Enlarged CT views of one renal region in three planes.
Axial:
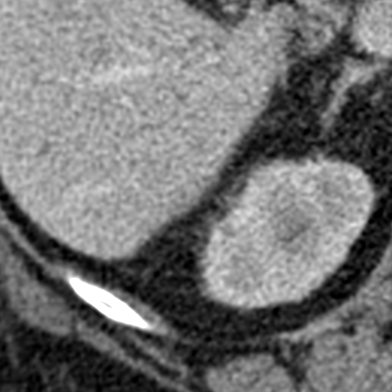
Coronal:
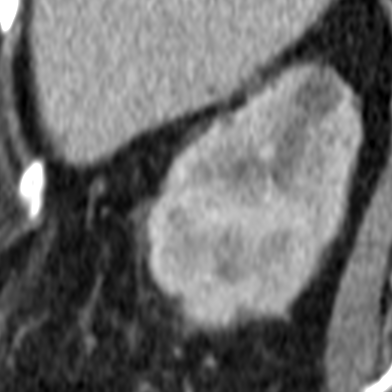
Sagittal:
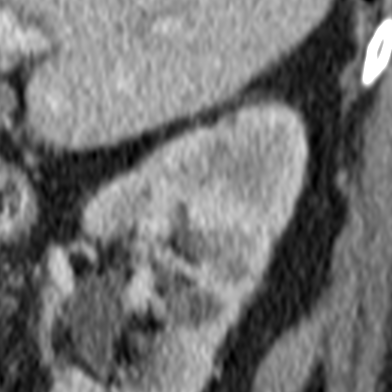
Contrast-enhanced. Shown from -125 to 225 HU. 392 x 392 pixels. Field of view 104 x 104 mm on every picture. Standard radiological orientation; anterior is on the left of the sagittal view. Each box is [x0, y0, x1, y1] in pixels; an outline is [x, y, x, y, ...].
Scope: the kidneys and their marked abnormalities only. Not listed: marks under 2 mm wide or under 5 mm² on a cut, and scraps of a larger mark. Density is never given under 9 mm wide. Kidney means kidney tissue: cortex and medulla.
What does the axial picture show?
Right kidney tissue: outline [318, 157, 325, 157, 328, 160, 340, 160, 343, 163, 349, 163, 352, 169, 358, 169, 365, 176, 365, 182, 371, 185, 371, 191, 374, 194, 371, 213, 365, 217, 362, 231, 350, 241, 343, 263, 334, 269, 312, 293, 297, 302, 276, 302, 264, 308, 236, 308, 233, 305, 224, 305, 212, 299, 205, 286, 205, 243, 208, 239, 208, 227, 213, 220, 223, 215, 226, 201, 235, 197, 254, 169, 260, 169, 269, 160, 314, 160]; the slice crosses its upper third.
Focal abnormality of the right kidney, at [218, 221, 237, 240]; under 5 mm on this cut.
Focal abnormality of the right kidney, at [372, 183, 390, 198]; only its edge is cut here.
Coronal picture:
Right kidney tissue: outline [296, 61, 327, 62, 334, 72, 342, 76, 356, 97, 361, 124, 361, 139, 356, 155, 355, 169, 349, 180, 343, 217, 321, 262, 309, 276, 300, 294, 276, 318, 258, 321, 250, 316, 243, 315, 238, 319, 235, 326, 225, 332, 215, 332, 206, 327, 198, 327, 189, 320, 178, 300, 163, 285, 149, 262, 146, 243, 149, 238, 148, 232, 154, 216, 157, 197, 178, 153, 196, 139, 213, 118, 219, 119, 224, 128, 233, 127, 234, 120, 229, 117, 229, 113, 242, 105, 248, 96, 261, 93, 274, 73].
- Right renal focal abnormality, at [130, 200, 158, 244]; only its edge is cut here.
- Focal abnormality of the right kidney, 6 x 5 mm, at [211, 257, 239, 280].
- Focal abnormality of the right kidney, at [219, 116, 237, 131]; smaller than 5 mm in this plane.
- Focal abnormality of the right kidney, upper third, 8 x 6 mm, at [241, 72, 272, 97].
- 13 x 13 mm focal abnormality of the right kidney, upper third, at [292, 67, 345, 120].
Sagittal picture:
Right kidney tissue: outline [255, 102, 277, 102, 296, 110, 305, 126, 308, 140, 308, 171, 302, 188, 296, 194, 296, 205, 292, 215, 281, 227, 272, 244, 269, 260, 262, 275, 242, 312, 234, 321, 228, 338, 219, 344, 214, 351, 217, 364, 214, 374, 202, 391, 140, 391, 142, 390, 142, 380, 137, 377, 131, 380, 131, 385, 137, 391, 51, 391, 54, 385, 59, 382, 111, 382, 117, 372, 142, 358, 148, 339, 161, 318, 156, 304, 161, 283, 177, 270, 189, 265, 193, 260, 192, 245, 181, 220, 165, 240, 159, 242, 145, 241, 134, 232, 126, 235, 100, 236, 90, 227, 85, 218, 93, 198, 116, 175, 127, 173, 134, 165, 142, 162, 165, 142, 174, 139, 188, 129, 198, 128, 219, 119, 226, 128, 235, 128, 238, 125, 237, 121, 231, 114, 238, 107, 248, 106] (partly outside the picture).
- Right renal focal abnormality, at [128, 375, 146, 391]; cut off by the picture's edge.
- Right renal focal abnormality, at [137, 184, 153, 198]; under 5 mm on this cut.
- Focal abnormality of the right kidney, 10 x 9 mm, at [185, 290, 226, 326].
- Focal abnormality of the right kidney, at [220, 115, 240, 131]; smaller than 5 mm in this plane.
- The right kidney has a focal abnormality of 6 x 5 mm, middle third, at [225, 258, 251, 282].
Axial [218, 221, 237, 240], coronal [219, 116, 237, 131] and sagittal [220, 115, 240, 131] show the same focal abnormality: right kidney, lateral upper third.